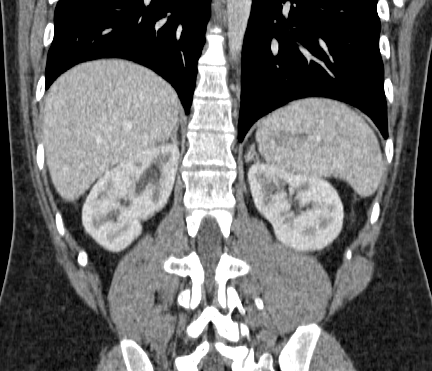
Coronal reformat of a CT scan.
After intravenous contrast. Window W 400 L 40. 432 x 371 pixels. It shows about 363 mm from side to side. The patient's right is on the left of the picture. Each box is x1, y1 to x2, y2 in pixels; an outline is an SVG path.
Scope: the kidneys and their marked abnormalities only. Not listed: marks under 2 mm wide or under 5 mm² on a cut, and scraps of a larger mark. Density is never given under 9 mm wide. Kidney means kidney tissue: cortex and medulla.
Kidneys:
Right kidney tissue: outline M162 145H176L177 149L179 150L180 157L178 160L174 185L172 187L170 196L166 204L161 211L152 216L151 218L148 220L141 221L140 234L125 250H122L120 252H111L109 250H106L95 241L82 225V209L84 208L88 196L102 175L112 168L118 166L127 159H131L136 155L142 154L148 150H152Z. Left kidney tissue: outline M254 163H263L267 166H274L278 170L286 171L294 175H310L312 177H320L322 179H326L328 183L331 184L334 190L337 192L341 204L343 206V226L341 228L338 238L324 250H315L313 252H301L299 250H291L280 243L275 236L274 228L270 222L259 213L253 202L249 184V170Z.
No abnormality is recorded in either kidney on this cut.